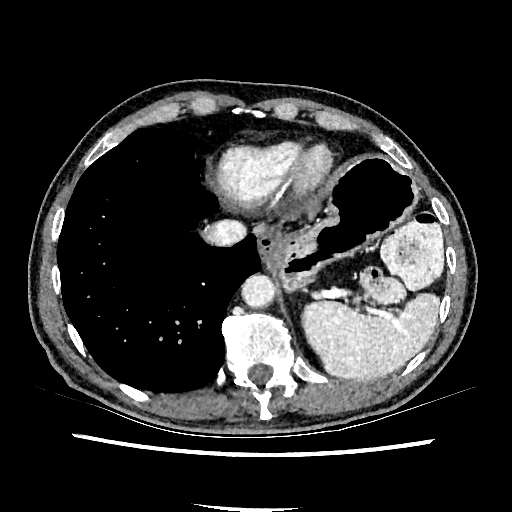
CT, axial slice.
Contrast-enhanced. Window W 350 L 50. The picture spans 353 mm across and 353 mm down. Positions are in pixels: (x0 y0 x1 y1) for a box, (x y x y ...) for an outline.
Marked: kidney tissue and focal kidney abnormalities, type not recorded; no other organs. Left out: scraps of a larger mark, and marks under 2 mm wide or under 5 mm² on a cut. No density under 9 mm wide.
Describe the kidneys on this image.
The slice lies above the level of the kidneys, by less than 3 cm; no kidney tissue is cut.